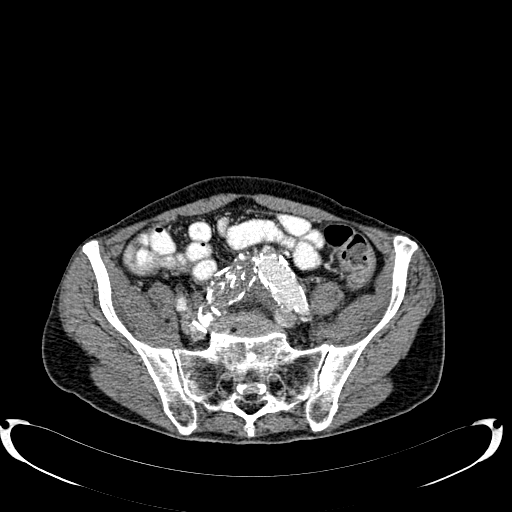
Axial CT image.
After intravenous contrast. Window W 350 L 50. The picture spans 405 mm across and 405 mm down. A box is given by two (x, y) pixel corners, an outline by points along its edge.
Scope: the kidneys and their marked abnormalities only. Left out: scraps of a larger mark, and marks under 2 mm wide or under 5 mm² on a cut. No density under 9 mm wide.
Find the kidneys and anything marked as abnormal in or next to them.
No kidney is on this slice, which lies about 6 cm below the level of the kidney.